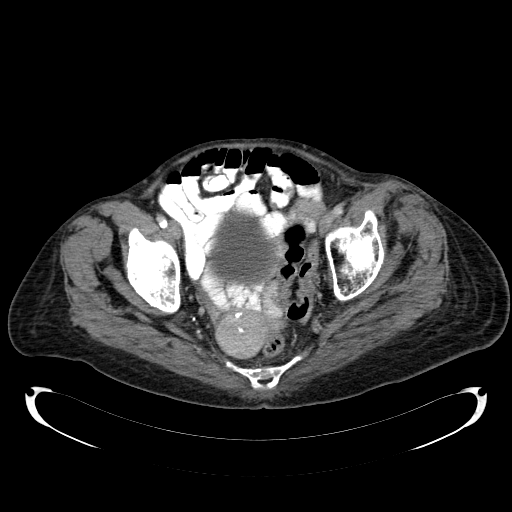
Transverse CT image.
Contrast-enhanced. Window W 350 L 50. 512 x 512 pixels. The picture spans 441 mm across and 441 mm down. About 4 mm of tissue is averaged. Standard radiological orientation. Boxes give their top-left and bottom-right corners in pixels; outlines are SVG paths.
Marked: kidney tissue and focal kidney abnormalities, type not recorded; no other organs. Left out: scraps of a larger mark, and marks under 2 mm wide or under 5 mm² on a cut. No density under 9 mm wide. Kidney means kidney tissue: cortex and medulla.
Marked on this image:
This slice is about 9 cm below the level of the kidneys and shows no kidney.